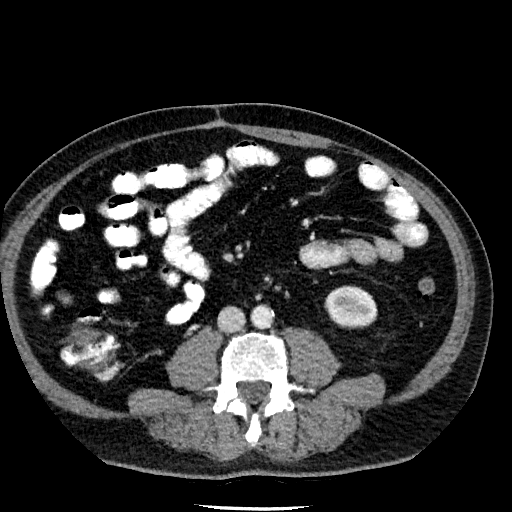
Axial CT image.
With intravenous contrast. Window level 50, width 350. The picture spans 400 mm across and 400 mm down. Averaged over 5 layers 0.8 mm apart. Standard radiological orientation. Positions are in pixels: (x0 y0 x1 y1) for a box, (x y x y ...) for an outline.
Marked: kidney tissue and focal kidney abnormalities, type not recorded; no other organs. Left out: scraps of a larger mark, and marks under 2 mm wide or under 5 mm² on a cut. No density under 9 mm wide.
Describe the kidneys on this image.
No right kidney on this image. Left kidney (325 285 377 327), at the level of its lower pole.
No focal abnormality is marked in the left kidney on this image.